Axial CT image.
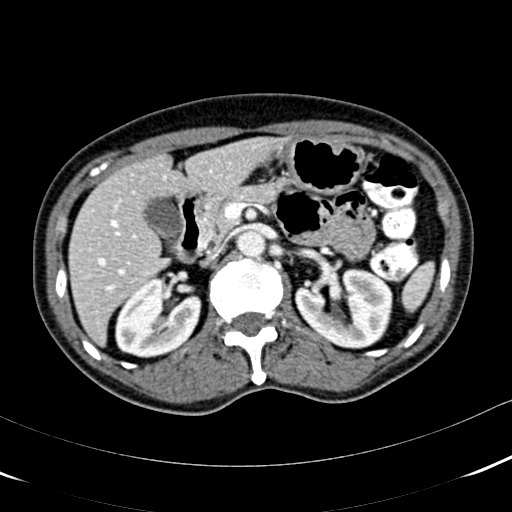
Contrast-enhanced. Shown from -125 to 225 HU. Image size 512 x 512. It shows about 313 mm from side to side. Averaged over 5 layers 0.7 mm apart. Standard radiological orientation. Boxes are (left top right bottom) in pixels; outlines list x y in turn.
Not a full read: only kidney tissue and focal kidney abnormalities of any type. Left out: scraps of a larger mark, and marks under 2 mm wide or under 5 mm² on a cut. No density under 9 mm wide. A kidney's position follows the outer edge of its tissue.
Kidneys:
Right kidney tissue: outline (150 280 160 280 164 283 164 299 162 300 162 311 159 317 157 318 157 321 152 325 152 327 155 330 161 329 164 326 167 317 170 315 170 312 176 308 178 304 180 304 185 299 188 298 200 299 200 317 198 318 198 322 196 323 195 329 192 330 191 334 188 336 188 339 182 345 179 345 177 348 174 348 172 352 168 352 165 355 158 355 157 357 137 357 136 355 128 355 127 353 122 352 117 344 117 320 119 314 123 310 124 304 128 302 128 299 131 297 132 294 135 293 141 286 148 283); the slice crosses its middle third. Left kidney tissue: outline (348 270 363 270 364 272 371 273 372 275 375 275 377 278 383 280 391 290 391 311 389 312 388 326 384 330 383 335 380 339 374 342 373 344 369 345 368 347 343 348 339 345 332 344 329 340 327 340 324 337 323 334 321 334 318 330 314 329 304 319 303 315 299 312 298 305 296 304 296 300 294 299 294 293 296 292 296 290 302 289 303 288 301 286 304 286 305 289 308 289 313 293 318 294 324 307 324 313 327 316 334 317 335 319 337 319 338 321 342 322 346 326 352 321 352 313 350 312 350 307 348 306 347 291 345 290 344 286 344 273); the slice crosses its middle third.
No focal abnormality is marked in either kidney on this image.